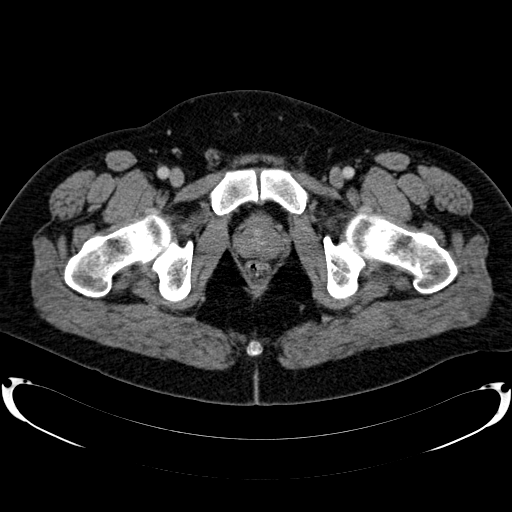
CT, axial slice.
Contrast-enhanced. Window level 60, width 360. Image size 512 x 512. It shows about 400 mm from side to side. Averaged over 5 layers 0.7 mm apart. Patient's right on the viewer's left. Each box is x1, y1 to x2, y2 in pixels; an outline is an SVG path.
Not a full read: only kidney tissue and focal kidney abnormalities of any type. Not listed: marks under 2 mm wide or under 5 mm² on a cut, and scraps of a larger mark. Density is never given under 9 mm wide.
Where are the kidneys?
This slice is roughly 21 cm below the level of the kidneys and shows no kidney.
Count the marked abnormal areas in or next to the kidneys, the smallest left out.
None.